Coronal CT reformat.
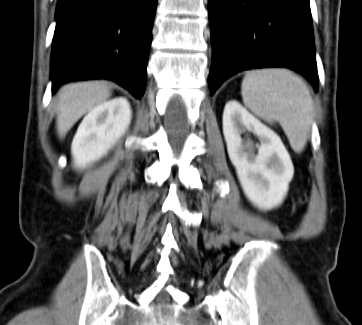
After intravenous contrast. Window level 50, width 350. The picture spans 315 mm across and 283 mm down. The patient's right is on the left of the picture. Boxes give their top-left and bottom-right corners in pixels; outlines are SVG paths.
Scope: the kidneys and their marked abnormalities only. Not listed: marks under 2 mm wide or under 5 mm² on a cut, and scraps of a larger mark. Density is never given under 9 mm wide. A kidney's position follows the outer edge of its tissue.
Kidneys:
Right kidney tissue: outline M113 98L128 99L132 111L130 127L116 141L114 147L99 160L82 169H77L72 161V145L74 135L78 130L79 124L91 109Z. Left kidney tissue: outline M227 100H238L252 115L278 134L290 155L294 171L293 178L288 186V190L284 200L275 209L267 212L258 209L246 197L242 189L240 181L237 177L238 172L235 169L228 155V151L226 148L227 142L223 134V113Z.
No focal abnormality is recorded in the left kidney on this cut.